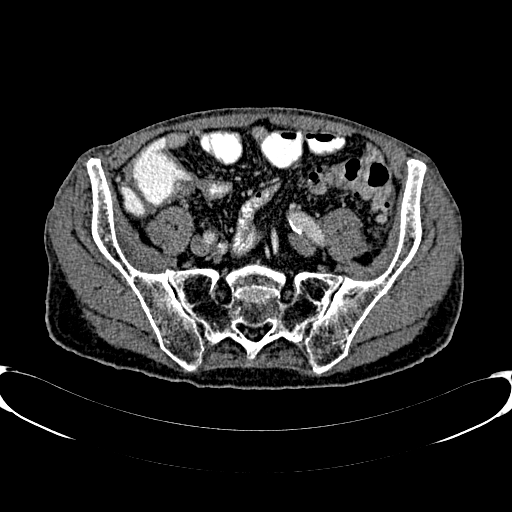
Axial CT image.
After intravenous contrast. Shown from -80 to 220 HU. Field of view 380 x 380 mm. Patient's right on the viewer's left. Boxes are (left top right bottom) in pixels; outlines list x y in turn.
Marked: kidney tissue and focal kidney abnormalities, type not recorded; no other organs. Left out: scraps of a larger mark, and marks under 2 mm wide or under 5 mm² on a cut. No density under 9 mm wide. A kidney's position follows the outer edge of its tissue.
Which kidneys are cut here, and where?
This slice is about 11 cm below the level of the kidneys and shows no kidney.
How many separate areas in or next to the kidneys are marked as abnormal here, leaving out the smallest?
None.